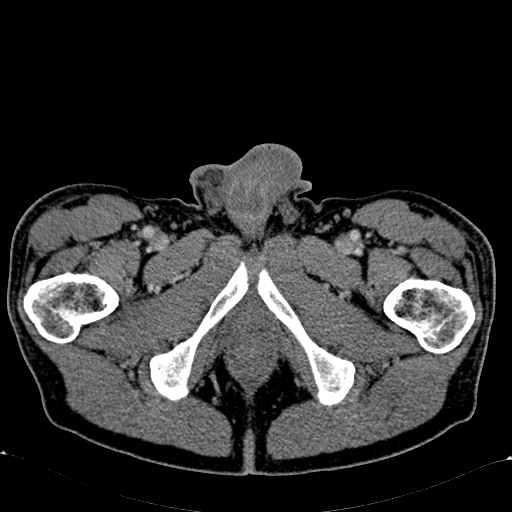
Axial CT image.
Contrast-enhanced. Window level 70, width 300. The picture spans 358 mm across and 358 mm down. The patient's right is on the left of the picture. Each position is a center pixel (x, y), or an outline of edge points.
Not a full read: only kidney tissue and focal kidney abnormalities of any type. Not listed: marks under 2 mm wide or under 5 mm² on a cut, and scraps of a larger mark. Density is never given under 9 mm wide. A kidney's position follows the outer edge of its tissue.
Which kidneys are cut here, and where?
No kidney is on this slice, which lies about 21 cm below the level of the kidney.
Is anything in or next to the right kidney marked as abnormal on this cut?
No.
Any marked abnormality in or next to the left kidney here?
No.